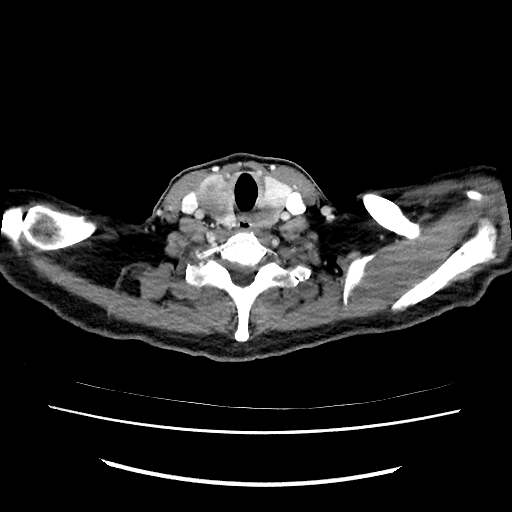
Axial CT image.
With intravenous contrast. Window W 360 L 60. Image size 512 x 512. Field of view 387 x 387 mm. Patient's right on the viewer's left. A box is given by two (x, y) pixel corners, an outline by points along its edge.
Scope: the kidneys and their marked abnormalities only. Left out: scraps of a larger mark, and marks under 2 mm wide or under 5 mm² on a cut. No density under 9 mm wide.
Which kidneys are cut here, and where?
No kidney is on this slice, which lies roughly 29 cm above the level of the kidney.
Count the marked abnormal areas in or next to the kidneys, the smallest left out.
None.